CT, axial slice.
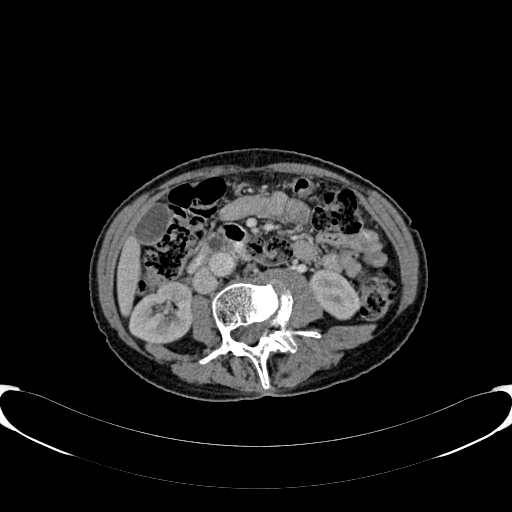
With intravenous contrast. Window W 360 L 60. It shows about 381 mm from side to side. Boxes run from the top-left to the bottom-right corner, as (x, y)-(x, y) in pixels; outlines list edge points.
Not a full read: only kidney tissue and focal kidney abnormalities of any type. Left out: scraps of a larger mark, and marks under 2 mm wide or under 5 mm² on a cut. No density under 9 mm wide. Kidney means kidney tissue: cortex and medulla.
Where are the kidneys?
Right kidney tissue: outline (172, 282) (180, 282) (185, 284) (189, 286) (192, 291) (191, 307) (193, 311) (193, 322) (188, 332) (177, 340) (164, 344) (154, 344) (133, 336) (129, 330) (129, 322) (133, 309) (148, 294) (155, 293) (158, 289). Left kidney tissue: outline (318, 271) (333, 271) (339, 274) (347, 281) (356, 292) (359, 297) (359, 305) (357, 311) (351, 318) (340, 320) (331, 316) (321, 307) (310, 284) (311, 276); the slice crosses its lower third.
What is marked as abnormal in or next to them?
No focal abnormality is marked in either kidney on this image.